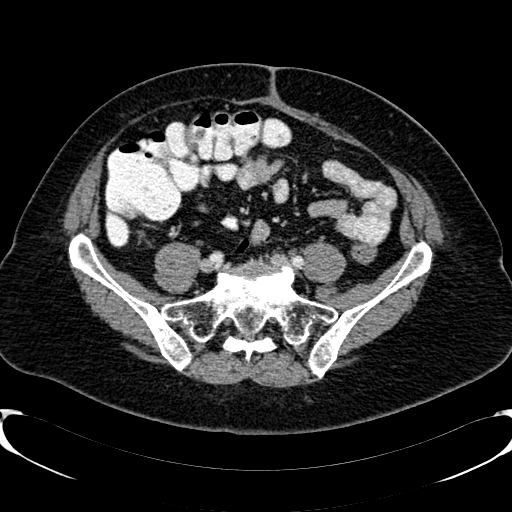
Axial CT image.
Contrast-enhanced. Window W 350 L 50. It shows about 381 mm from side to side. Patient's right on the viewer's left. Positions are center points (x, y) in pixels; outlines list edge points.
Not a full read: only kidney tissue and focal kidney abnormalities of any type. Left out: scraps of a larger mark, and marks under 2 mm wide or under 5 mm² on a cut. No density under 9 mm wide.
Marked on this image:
No kidney is on this slice, which lies roughly 6 cm below the level of the kidneys.